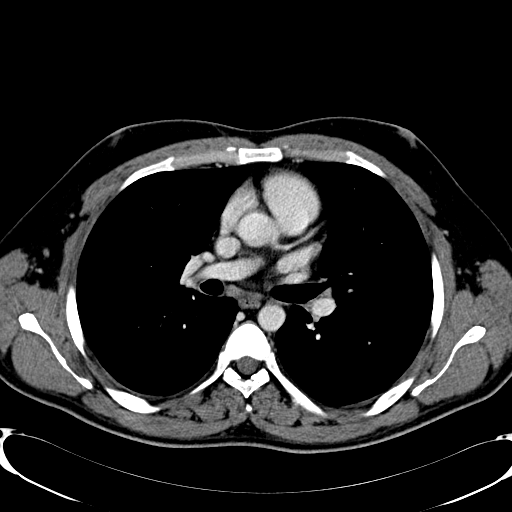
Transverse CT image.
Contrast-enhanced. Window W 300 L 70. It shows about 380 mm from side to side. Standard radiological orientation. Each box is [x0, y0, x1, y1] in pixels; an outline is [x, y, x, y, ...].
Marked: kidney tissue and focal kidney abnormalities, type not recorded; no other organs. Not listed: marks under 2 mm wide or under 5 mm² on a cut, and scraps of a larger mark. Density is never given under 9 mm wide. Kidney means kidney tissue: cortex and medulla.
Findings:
This slice is roughly 14 cm above the level of the kidneys and shows no kidney.